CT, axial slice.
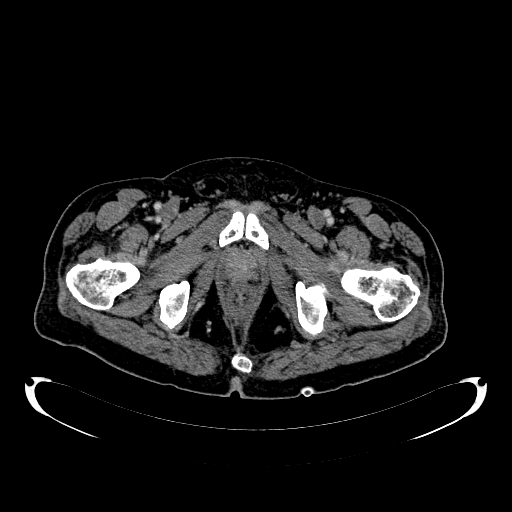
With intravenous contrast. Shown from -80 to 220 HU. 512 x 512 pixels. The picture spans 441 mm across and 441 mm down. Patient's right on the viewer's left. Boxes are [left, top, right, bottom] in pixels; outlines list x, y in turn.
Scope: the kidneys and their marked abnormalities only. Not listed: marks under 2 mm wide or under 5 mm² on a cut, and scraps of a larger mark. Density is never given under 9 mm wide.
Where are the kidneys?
No kidney is on this slice, which lies roughly 15 cm below the level of the kidneys.
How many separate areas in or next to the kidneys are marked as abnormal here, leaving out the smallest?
None.